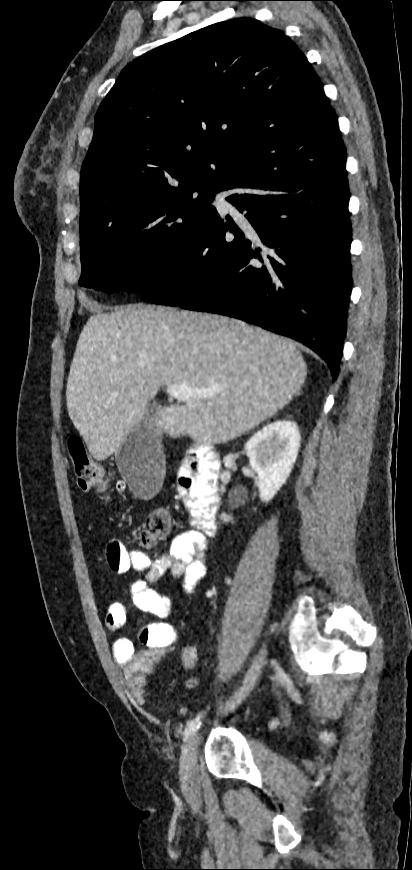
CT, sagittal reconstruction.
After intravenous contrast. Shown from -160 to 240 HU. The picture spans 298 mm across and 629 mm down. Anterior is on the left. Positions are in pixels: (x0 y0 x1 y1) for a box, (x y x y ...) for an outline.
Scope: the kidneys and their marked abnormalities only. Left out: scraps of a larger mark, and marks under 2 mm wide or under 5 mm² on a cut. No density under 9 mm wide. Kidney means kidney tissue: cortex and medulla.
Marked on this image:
Right kidney tissue: outline (286 419 290 419 297 427 301 445 296 452 295 462 285 481 273 495 270 497 265 497 259 489 259 473 251 464 250 456 246 451 246 444 262 428 275 422).
No focal abnormality is marked in the right kidney on this image.